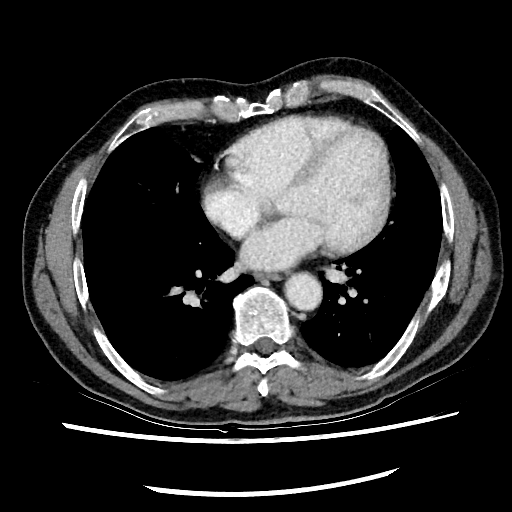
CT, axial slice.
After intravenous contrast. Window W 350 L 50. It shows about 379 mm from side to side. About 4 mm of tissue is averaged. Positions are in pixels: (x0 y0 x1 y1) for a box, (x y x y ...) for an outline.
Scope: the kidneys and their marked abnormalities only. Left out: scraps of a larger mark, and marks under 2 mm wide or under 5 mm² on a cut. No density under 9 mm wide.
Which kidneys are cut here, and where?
This slice is about 11 cm above the level of the kidneys and shows no kidney.
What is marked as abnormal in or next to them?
None.